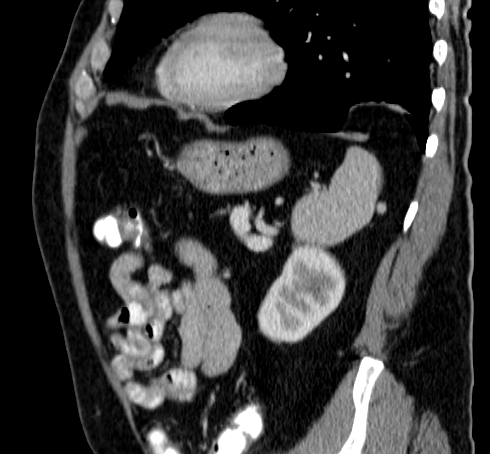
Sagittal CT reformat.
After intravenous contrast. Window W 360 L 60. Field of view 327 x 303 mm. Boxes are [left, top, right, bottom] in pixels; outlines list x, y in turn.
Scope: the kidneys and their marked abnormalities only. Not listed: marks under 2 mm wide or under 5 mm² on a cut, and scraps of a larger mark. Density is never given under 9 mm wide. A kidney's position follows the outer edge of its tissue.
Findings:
Left kidney tissue: [256, 243, 347, 346].
0.6 x 0.4 cm focal abnormality of the left kidney, middle third, at [313, 284, 321, 295].